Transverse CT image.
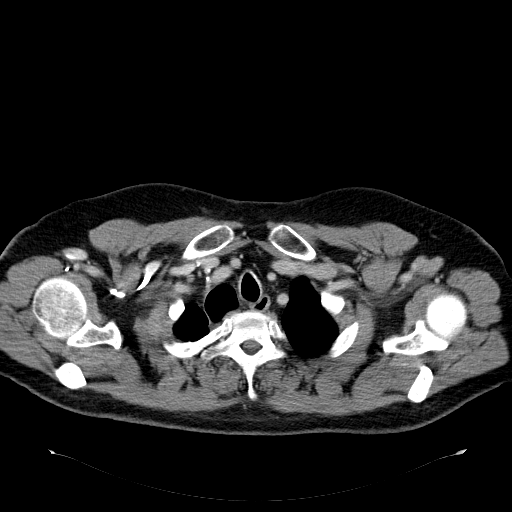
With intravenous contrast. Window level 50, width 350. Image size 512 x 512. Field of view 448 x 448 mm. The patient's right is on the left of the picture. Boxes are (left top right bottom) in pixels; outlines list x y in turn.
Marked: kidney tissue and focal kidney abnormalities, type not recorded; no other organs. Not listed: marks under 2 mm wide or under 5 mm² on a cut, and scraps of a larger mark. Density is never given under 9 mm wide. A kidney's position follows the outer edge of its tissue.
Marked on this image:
The slice lies above the level of the kidneys, by about 27 cm; no kidney tissue is cut.